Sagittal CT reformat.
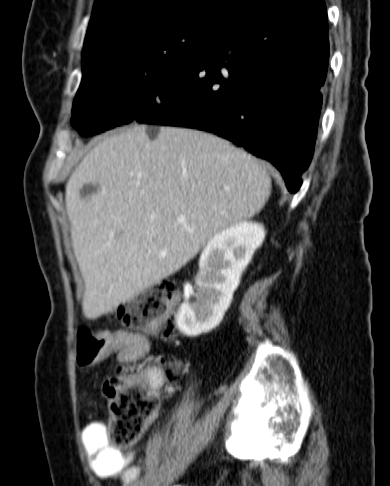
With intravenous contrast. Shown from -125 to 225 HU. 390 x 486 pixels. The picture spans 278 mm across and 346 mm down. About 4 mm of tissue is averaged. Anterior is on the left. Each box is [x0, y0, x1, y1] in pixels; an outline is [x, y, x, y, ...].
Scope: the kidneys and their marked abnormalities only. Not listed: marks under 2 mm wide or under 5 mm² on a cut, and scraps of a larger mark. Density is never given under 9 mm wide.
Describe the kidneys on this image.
The right renal parenchyma is at [174, 220, 267, 339].
No lesion is recorded in the right kidney on this cut.